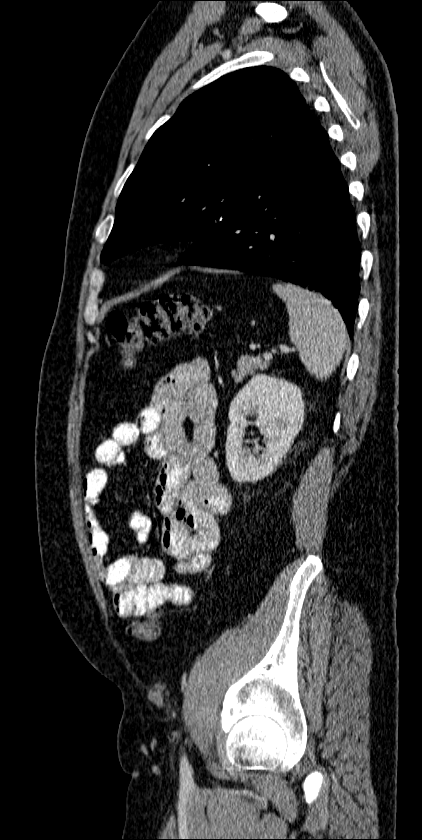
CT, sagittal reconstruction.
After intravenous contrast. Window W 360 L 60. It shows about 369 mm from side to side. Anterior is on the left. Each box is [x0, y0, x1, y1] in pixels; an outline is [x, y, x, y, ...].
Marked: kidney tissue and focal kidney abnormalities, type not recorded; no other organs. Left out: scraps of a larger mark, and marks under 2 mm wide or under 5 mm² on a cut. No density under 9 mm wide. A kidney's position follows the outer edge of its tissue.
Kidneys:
The left renal parenchyma is at [224, 373, 306, 484].
The left kidney shows no marked focal abnormality here.